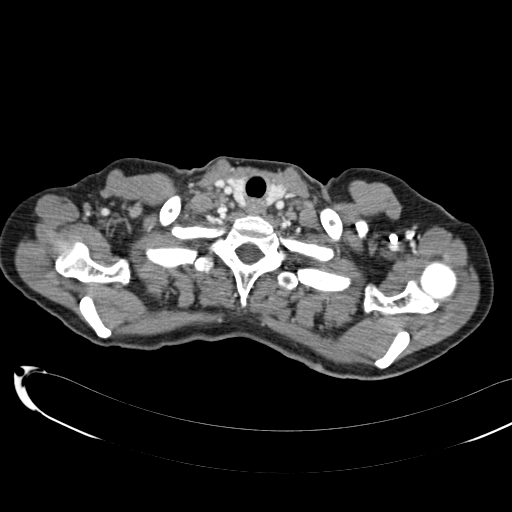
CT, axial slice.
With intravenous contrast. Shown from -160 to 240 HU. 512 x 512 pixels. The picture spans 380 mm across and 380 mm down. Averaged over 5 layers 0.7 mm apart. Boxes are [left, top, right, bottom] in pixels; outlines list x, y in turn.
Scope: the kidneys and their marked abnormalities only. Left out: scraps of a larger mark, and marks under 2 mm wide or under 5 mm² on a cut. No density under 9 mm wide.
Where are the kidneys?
The slice lies above the level of the kidneys, by about 24 cm; no kidney tissue is cut.
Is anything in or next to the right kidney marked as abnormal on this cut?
No.
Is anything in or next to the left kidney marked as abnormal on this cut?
No.